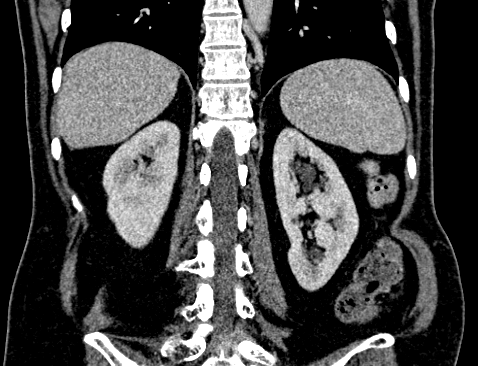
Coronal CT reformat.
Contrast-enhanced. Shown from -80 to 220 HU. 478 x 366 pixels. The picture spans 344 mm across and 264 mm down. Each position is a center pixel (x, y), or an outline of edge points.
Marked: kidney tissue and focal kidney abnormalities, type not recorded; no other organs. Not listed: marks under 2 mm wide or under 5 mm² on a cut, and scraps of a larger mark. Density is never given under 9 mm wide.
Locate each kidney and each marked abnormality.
Right kidney tissue: outline (162, 120) (167, 120) (176, 124) (180, 131) (178, 169) (172, 187) (170, 203) (163, 216) (161, 225) (156, 230) (152, 239) (148, 243) (140, 247) (128, 243) (121, 237) (117, 231) (107, 210) (108, 199) (106, 191) (103, 187) (103, 174) (106, 163) (119, 146) (131, 138) (141, 129). Left kidney tissue: outline (286, 128) (298, 130) (334, 160) (350, 190) (359, 217) (358, 234) (353, 242) (349, 253) (341, 262) (331, 279) (324, 286) (315, 291) (309, 291) (301, 287) (296, 280) (289, 265) (289, 239) (283, 225) (281, 214) (276, 202) (276, 190) (272, 166) (273, 148) (280, 132).
Left renal focal lesion, at center (293, 221); under 5 mm on this cut.
The right kidney shows no marked focal lesion here.